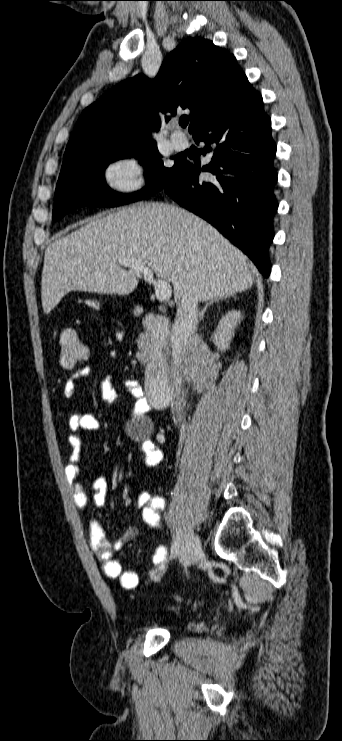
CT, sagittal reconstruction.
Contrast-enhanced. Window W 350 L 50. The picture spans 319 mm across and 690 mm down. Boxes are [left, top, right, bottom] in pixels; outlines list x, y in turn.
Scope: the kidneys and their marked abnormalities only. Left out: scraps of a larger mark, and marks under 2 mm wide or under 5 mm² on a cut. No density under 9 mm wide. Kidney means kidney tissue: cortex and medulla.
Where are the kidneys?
Right kidney tissue: in three parts, [179, 348, 191, 368], [202, 378, 219, 393] and outline [231, 312, 235, 312, 240, 316, 240, 319, 238, 322, 238, 325, 234, 331, 234, 335, 231, 339, 228, 348, 225, 351, 221, 351, 217, 345, 216, 330, 224, 317].
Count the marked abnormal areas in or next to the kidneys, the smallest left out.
One.
- The right kidney has an abnormality of 51 x 33 mm, anterior part, outline [196, 335, 200, 339, 203, 338, 206, 347, 210, 353, 209, 357, 215, 359, 219, 364, 217, 377, 214, 382, 211, 383, 209, 381, 201, 390, 198, 390, 197, 380, 202, 379, 197, 378, 195, 379, 189, 378, 189, 368, 183, 366, 187, 366, 189, 364, 189, 359, 187, 357, 189, 355, 188, 354, 189, 351, 185, 348, 189, 346, 190, 338, 191, 337, 194, 339]; about 65 HU inside, close to the kidney tissue beside it (about 55 HU).